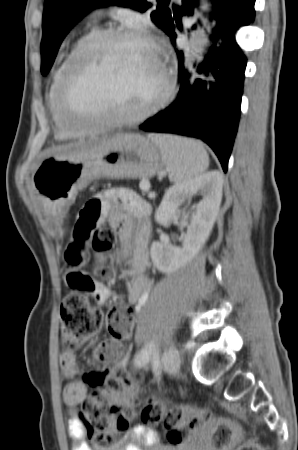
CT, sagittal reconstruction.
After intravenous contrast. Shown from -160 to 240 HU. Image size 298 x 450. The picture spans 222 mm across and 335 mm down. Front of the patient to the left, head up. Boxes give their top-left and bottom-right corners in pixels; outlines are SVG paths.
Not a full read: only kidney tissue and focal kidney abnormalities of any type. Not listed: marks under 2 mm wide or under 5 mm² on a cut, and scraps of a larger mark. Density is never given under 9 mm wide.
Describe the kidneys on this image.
Left kidney tissue: outline M214 169L219 170L223 174L224 178L222 199L219 212L208 237L206 245L194 259L184 266L171 273H161L154 267L152 263V243L155 241L166 242V246L167 248L170 245L177 248L179 247L184 241L183 234H185L188 231L189 225L194 216V212L198 207L199 202L203 198V197L200 195L194 196L190 200H187L177 213V217L171 220V223L169 225L158 224L155 218L160 202L173 184L179 183L195 175H199Z.
No focal abnormality is recorded in the left kidney on this cut.